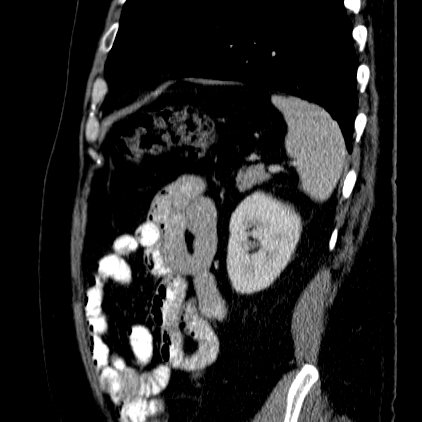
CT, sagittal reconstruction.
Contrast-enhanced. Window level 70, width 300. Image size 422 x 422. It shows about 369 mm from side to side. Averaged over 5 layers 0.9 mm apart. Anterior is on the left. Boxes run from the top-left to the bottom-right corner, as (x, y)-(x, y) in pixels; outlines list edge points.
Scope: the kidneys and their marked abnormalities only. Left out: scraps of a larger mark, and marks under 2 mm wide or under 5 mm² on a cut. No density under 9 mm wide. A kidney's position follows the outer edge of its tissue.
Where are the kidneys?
Left kidney (225, 191)-(303, 295).
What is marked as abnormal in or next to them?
None to list on this cut.